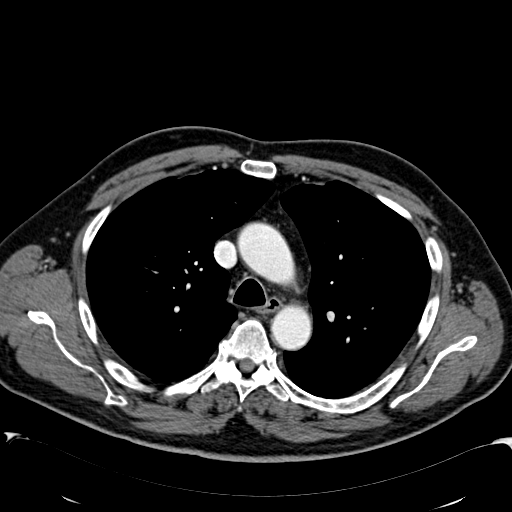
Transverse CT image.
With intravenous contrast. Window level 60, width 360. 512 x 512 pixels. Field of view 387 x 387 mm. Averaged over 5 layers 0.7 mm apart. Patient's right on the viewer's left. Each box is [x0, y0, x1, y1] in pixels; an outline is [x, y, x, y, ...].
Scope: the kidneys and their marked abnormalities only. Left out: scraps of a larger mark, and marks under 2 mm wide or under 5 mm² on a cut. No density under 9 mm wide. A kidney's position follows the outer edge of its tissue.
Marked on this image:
The slice lies above the level of the kidneys, by roughly 17 cm; no kidney tissue is cut.